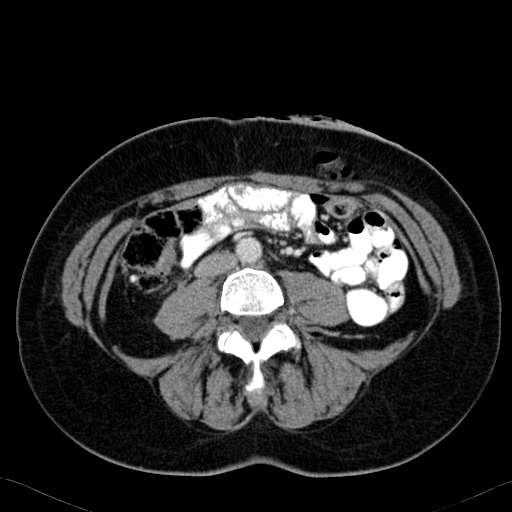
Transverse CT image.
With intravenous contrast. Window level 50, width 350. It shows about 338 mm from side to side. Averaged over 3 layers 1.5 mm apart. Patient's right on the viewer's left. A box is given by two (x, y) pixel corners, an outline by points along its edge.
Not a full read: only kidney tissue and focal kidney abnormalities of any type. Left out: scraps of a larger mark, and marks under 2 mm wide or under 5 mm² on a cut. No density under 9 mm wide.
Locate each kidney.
This slice is less than 3 cm below the level of the kidneys and shows no kidney.
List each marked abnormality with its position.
None.